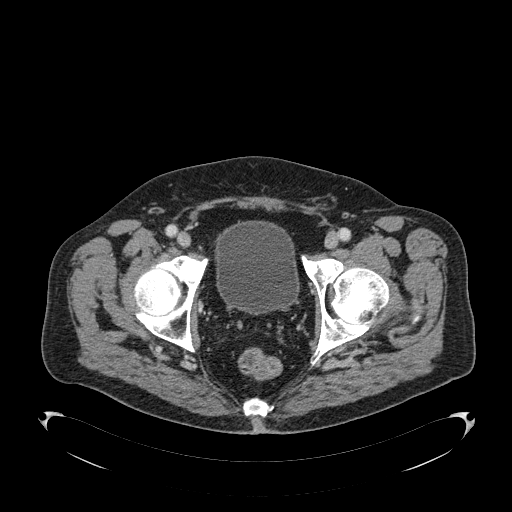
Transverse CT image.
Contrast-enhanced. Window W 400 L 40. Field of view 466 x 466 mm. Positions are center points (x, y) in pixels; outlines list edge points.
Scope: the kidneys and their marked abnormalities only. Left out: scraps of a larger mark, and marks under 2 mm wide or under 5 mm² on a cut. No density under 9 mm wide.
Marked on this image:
This slice is about 20 cm below the level of the kidneys and shows no kidney.